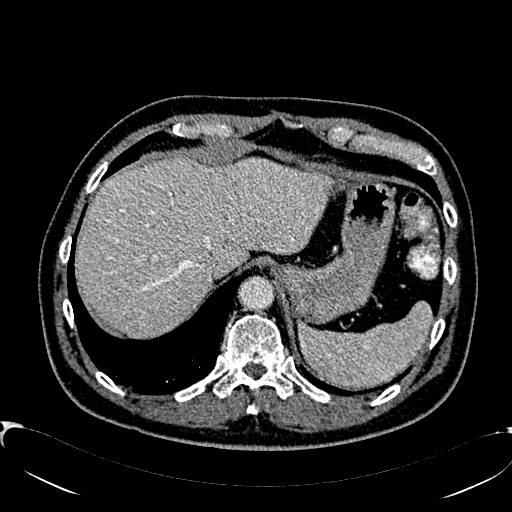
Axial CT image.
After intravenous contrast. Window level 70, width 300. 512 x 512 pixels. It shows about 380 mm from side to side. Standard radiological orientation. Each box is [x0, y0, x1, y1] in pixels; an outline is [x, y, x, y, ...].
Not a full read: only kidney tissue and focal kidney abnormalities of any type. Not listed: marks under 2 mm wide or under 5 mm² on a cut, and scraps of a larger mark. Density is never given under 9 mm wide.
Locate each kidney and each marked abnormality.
The slice lies above the level of the kidney, by about 3 cm; no kidney tissue is cut.